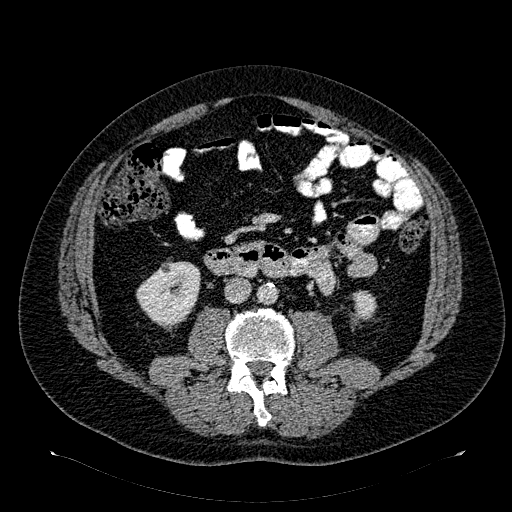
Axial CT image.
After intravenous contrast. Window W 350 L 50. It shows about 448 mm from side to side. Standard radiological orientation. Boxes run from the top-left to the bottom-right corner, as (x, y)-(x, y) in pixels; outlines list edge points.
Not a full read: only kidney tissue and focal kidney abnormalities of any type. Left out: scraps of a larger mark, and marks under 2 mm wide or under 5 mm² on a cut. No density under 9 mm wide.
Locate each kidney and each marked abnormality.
Right kidney tissue: outline (176, 262) (190, 262) (198, 270) (200, 274) (200, 287) (198, 297) (195, 300) (195, 303) (190, 312) (185, 316) (183, 320) (176, 323) (173, 326) (167, 326) (164, 323) (154, 321) (151, 318) (150, 314) (144, 309) (141, 302) (139, 301) (138, 289) (142, 286) (144, 282) (159, 270) (162, 270) (165, 273) (169, 273) (171, 271) (170, 267) (173, 263), cut through its lower third. The left renal parenchyma is at (353, 292)-(375, 320); the slice crosses its lower third.
[{"finding": "focal lesion", "kidney": "right", "site": "anterior part", "size": "1.3 x 1.0 cm", "density": "average density 25 HU, hypodense to the adjacent parenchyma (135 HU)", "location": "(160, 258)-(173, 274)"}]
The left kidney shows no marked focal lesion here.